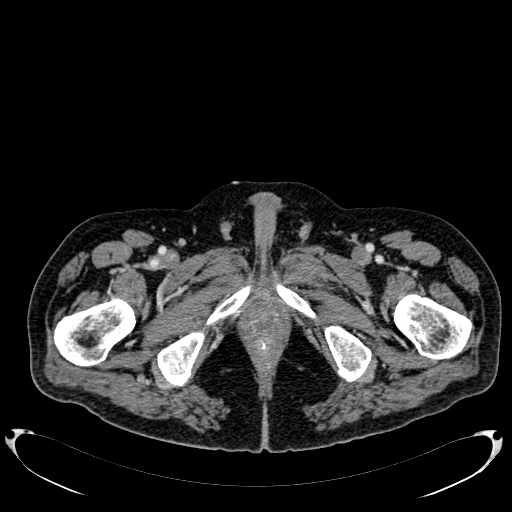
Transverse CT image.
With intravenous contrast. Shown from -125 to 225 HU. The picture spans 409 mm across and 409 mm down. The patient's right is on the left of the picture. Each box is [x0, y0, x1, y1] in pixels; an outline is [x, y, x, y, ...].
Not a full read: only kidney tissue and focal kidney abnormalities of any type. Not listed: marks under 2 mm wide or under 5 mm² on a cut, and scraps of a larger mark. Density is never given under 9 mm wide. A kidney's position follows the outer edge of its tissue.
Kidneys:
The slice lies below the level of the kidneys, by roughly 23 cm; no kidney tissue is cut.